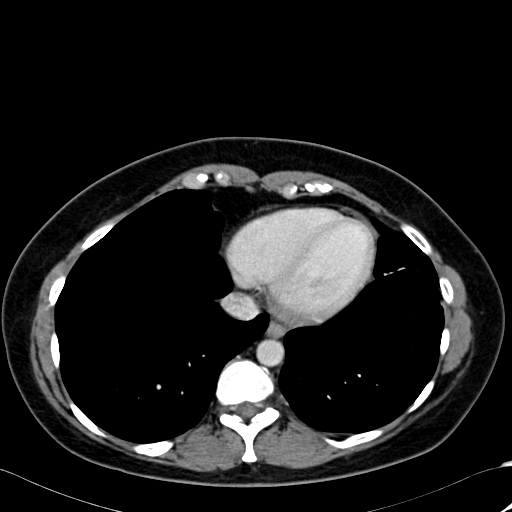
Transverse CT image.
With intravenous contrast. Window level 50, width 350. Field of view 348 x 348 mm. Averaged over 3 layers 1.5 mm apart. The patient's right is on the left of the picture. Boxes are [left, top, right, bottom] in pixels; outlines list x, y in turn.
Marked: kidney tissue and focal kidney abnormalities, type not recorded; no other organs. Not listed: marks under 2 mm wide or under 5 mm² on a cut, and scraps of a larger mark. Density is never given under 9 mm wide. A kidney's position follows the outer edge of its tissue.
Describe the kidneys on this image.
No kidney is on this slice, which lies roughly 5 cm above the level of the kidneys.